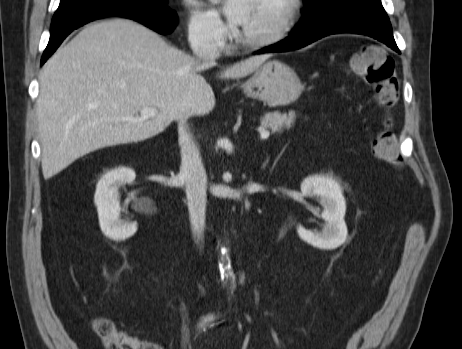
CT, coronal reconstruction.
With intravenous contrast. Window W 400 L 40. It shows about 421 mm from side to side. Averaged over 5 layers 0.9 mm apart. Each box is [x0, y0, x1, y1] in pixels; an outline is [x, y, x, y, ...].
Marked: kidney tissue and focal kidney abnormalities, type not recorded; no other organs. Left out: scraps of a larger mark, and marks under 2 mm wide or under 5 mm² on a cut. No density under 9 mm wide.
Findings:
Right kidney [92, 165, 139, 243]. The left renal parenchyma is at [295, 174, 350, 252].
No focal abnormality is recorded in either kidney on this cut.